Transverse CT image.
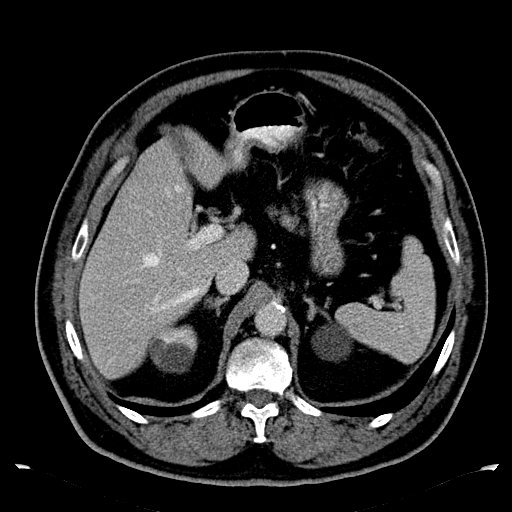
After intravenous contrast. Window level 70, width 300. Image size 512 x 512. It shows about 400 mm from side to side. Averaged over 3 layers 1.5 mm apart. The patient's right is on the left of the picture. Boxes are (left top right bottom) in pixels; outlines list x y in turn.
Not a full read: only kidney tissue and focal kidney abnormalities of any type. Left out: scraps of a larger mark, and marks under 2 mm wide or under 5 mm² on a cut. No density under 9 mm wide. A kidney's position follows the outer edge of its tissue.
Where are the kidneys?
Right kidney tissue: outline (186 326 191 326 196 332 197 335 197 353 193 349 191 350 184 343 179 343 178 342 167 343 164 339 159 338 160 334 164 332 165 330 185 328); the slice crosses its upper pole. On the left, this cut meets only the abnormality; it joins the kidney tissue on other slices.
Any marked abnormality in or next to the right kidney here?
Yes. The right kidney has an abnormality of 36 x 28 mm, posterolateral part, outline (156 338 163 338 168 343 179 342 187 344 194 353 194 360 189 370 182 374 171 374 164 372 159 368 150 358 150 347 152 342); attenuation near 15 HU, darker than the nearby kidney tissue (about 105 HU).
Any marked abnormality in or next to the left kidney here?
Yes. The left kidney has an abnormality of 33 x 32 mm, outline (329 322 340 323 348 333 352 342 351 353 349 356 339 361 320 360 316 356 311 345 311 338 315 331 320 326); average density 5 HU, near water density.